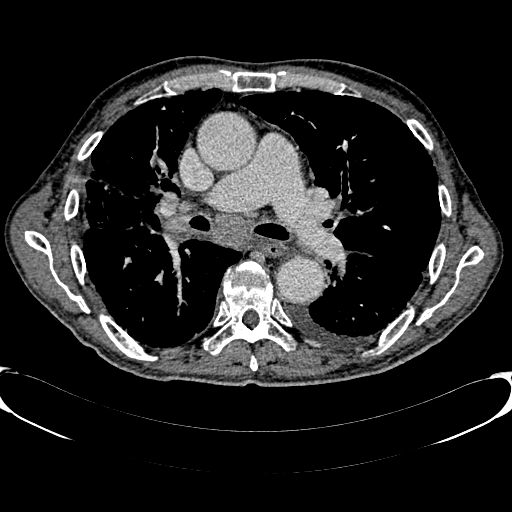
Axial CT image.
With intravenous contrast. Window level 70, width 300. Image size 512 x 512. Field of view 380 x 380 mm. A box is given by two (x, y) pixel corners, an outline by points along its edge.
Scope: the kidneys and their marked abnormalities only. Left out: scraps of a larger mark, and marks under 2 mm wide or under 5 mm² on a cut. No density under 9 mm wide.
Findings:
This slice is roughly 15 cm above the level of the kidneys and shows no kidney.